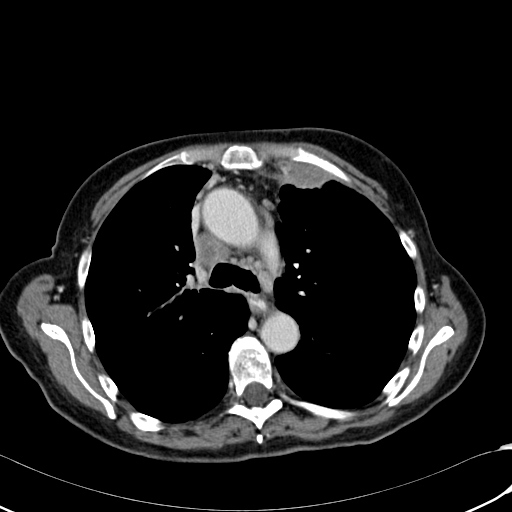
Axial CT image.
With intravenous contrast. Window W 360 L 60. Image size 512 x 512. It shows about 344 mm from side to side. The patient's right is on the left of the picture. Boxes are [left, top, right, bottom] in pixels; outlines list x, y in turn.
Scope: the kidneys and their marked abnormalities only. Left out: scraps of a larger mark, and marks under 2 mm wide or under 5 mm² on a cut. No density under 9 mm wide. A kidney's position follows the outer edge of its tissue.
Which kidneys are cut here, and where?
The slice lies above the level of the kidneys, by roughly 15 cm; no kidney tissue is cut.
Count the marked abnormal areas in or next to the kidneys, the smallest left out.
None.